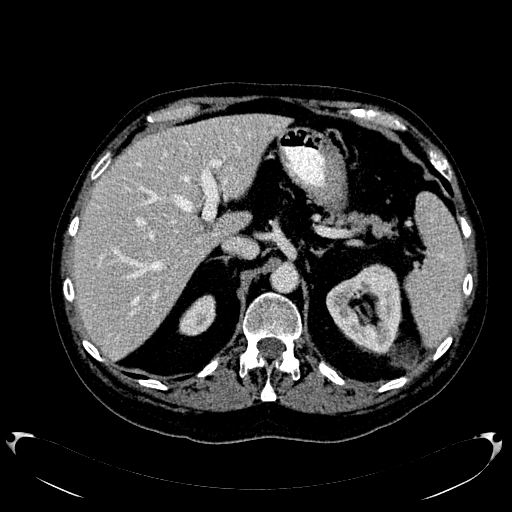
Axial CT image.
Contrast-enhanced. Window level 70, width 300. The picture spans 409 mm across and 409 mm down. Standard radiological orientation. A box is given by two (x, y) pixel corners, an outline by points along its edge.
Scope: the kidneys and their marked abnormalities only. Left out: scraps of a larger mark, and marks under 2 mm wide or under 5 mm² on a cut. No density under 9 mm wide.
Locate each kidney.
Right kidney (177, 293)-(217, 336), at the level of its upper third. Left kidney tissue: outline (374, 265) (384, 266) (393, 272) (400, 292) (400, 320) (398, 323) (396, 336) (393, 340) (393, 342) (395, 345) (390, 350) (390, 356) (378, 351) (377, 352) (368, 350) (365, 347) (353, 342) (350, 338) (348, 338) (339, 328) (339, 326) (334, 322) (332, 315) (326, 305) (326, 299) (329, 292) (340, 284) (340, 282) (344, 282) (353, 277) (356, 277) (363, 270).
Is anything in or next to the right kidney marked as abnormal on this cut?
No. No focal lesion is recorded in the right kidney on this cut.
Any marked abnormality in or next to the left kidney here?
Yes. 23 by 21 mm focal lesion of the left kidney, posterolateral part, outline (395, 344) (408, 344) (417, 346) (418, 349) (417, 357) (415, 364) (412, 367) (406, 367) (399, 364) (396, 364) (395, 361) (390, 356) (390, 349); attenuation near -5 HU, hypodense to the adjacent parenchyma (115 HU).